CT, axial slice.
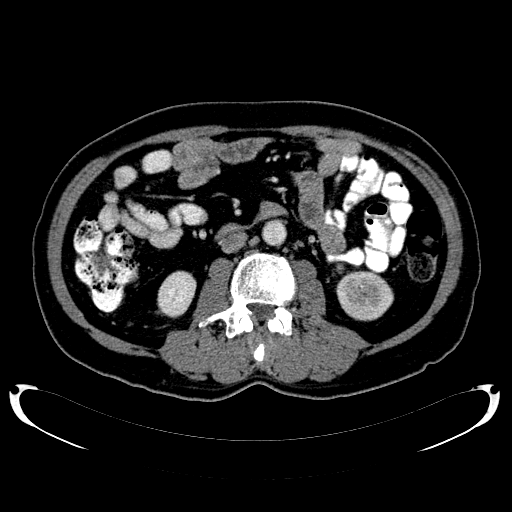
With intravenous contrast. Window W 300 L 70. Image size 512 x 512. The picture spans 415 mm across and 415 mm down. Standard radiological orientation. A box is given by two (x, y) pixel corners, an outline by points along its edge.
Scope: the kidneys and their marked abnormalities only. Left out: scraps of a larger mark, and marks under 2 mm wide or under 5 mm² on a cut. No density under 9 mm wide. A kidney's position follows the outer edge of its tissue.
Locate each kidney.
The right renal parenchyma is at (157, 269)-(198, 318), cut through its lower pole. The left renal parenchyma is at (335, 269)-(396, 323), cut through its lower pole.
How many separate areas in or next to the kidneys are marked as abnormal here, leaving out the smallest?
None.
No focal abnormality is marked in either kidney on this image.